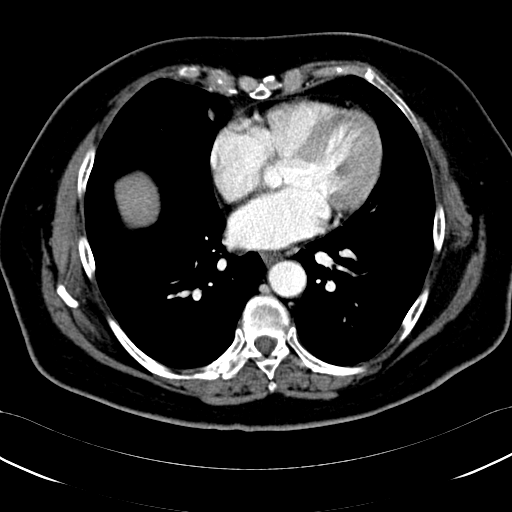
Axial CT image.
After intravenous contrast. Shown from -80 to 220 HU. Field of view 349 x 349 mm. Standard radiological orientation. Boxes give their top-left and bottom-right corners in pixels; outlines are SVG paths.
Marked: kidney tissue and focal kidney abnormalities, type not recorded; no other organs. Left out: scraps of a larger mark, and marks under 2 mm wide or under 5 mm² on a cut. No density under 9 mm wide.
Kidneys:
No kidney is on this slice, which lies roughly 8 cm above the level of the kidneys.